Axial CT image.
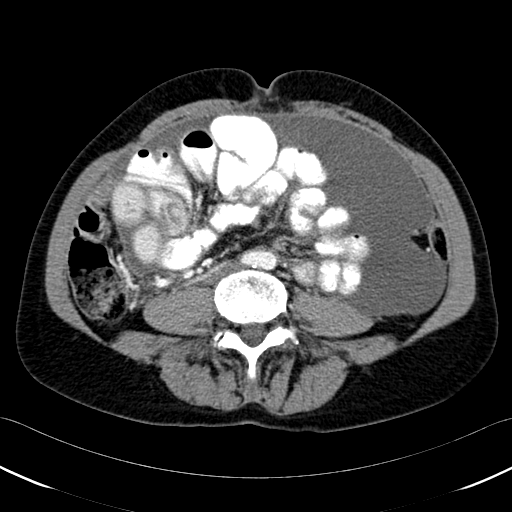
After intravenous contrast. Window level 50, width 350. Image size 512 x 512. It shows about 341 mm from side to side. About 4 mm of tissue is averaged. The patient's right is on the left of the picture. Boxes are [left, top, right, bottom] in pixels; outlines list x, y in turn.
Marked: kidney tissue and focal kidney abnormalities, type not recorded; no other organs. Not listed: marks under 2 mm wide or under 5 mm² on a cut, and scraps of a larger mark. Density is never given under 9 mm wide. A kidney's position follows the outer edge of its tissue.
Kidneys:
No kidney is on this slice, which lies roughly 3 cm below the level of the kidneys.